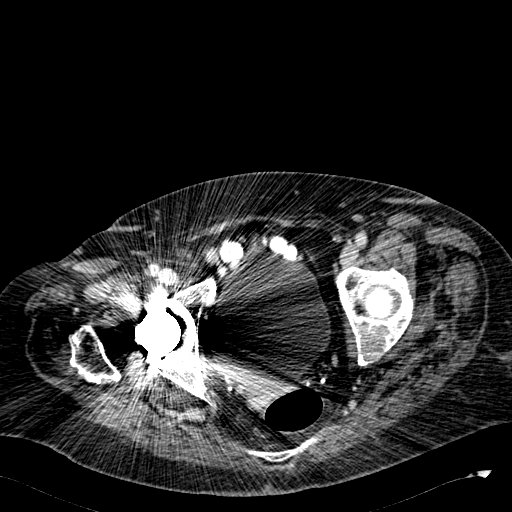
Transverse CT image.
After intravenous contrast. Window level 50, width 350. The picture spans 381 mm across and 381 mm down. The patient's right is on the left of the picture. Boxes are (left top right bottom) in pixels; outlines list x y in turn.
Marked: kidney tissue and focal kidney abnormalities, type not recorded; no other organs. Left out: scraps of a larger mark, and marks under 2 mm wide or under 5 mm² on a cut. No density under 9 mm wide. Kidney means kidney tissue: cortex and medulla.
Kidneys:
No kidney is on this slice, which lies about 13 cm below the level of the kidneys.